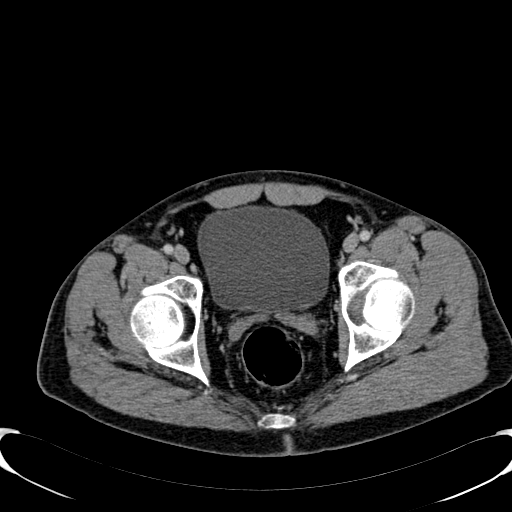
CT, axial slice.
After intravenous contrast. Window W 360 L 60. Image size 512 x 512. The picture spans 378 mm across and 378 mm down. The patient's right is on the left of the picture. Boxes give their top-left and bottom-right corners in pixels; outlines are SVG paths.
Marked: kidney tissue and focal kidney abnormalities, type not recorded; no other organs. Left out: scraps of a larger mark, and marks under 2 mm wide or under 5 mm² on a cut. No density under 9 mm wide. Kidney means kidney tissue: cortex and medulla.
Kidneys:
No kidney is on this slice, which lies about 13 cm below the level of the kidney.